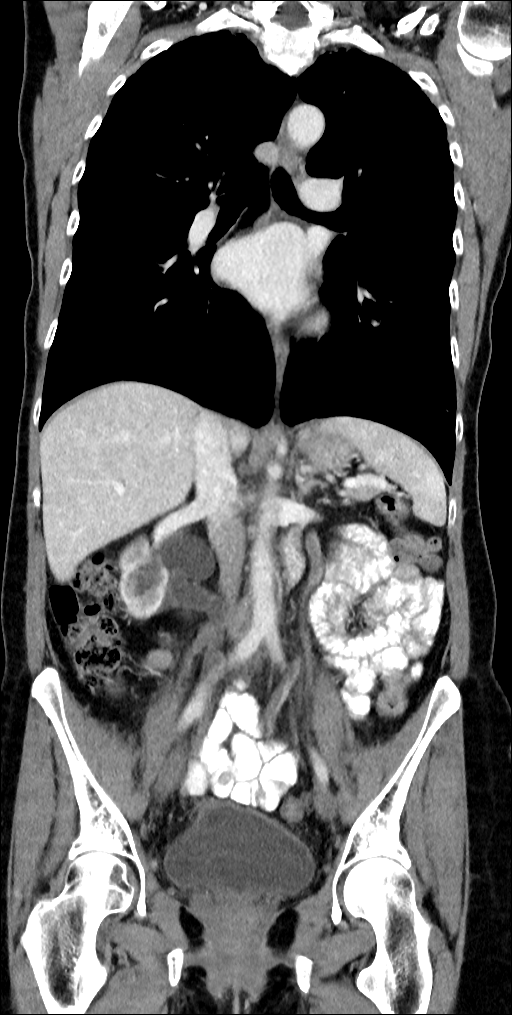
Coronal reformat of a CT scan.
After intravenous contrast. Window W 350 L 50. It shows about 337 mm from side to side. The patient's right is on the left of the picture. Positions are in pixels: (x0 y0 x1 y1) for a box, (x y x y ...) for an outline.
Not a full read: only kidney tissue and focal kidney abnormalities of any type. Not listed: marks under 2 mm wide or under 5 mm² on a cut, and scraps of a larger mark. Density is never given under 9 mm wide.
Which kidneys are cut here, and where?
Right kidney tissue: (119 537 171 621). No left kidney on this image.
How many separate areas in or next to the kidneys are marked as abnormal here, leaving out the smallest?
None.
No focal lesion is recorded in the right kidney on this cut.